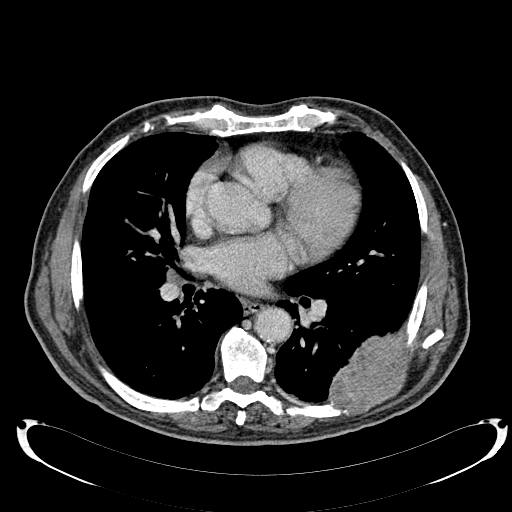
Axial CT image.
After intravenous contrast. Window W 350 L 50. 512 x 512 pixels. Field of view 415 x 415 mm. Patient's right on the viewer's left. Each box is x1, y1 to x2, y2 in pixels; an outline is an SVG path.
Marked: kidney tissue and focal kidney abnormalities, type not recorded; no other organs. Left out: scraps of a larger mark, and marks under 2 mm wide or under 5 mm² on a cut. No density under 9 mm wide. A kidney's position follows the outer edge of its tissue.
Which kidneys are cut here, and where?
This slice is roughly 16 cm above the level of the kidneys and shows no kidney.
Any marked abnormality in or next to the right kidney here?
No.
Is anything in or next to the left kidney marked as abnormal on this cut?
No.